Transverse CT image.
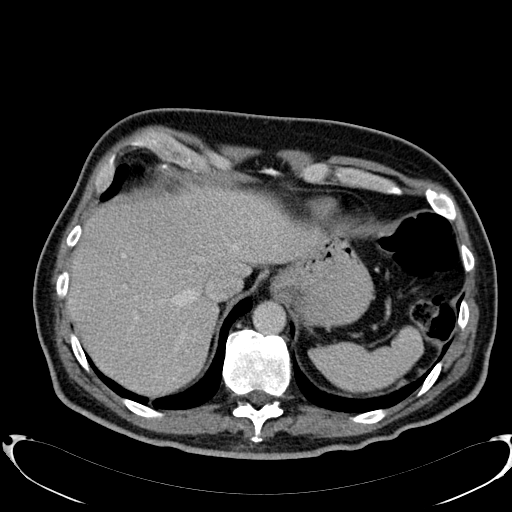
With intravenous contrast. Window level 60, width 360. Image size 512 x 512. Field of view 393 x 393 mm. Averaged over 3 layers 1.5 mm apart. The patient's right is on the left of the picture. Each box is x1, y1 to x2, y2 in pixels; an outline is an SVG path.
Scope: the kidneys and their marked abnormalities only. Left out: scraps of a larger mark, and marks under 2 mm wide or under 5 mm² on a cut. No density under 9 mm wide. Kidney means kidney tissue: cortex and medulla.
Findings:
This slice is about 5 cm above the level of the kidneys and shows no kidney.